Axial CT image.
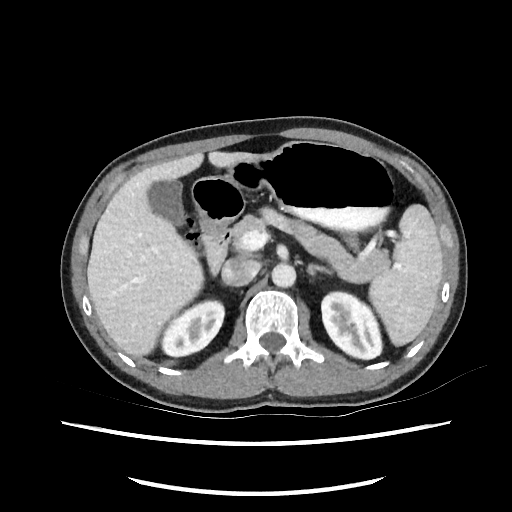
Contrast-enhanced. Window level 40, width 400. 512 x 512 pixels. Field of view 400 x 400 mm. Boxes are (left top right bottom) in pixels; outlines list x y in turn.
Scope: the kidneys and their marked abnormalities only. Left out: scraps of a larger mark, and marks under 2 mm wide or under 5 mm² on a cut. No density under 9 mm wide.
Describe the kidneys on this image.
Right kidney tissue: outline (206 301 219 301 223 305 225 310 222 326 212 342 202 350 186 357 171 357 166 354 163 349 164 336 175 319 189 308), at the level of its upper third. Left kidney tissue: outline (334 291 345 291 351 293 364 301 373 312 379 325 382 343 382 353 375 357 374 359 361 360 345 353 336 346 327 333 321 315 321 302 327 294); the slice crosses its upper third.
No focal abnormality is recorded in either kidney on this cut.